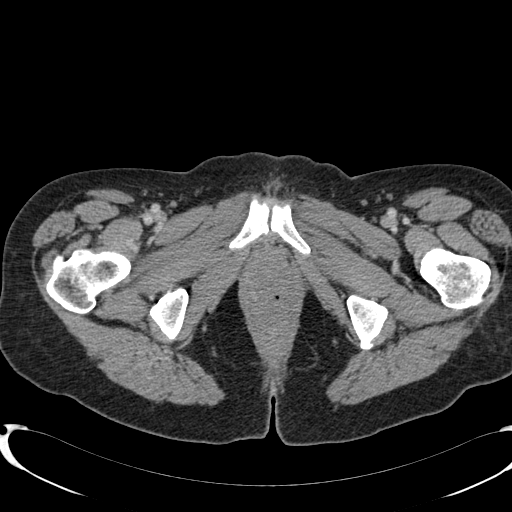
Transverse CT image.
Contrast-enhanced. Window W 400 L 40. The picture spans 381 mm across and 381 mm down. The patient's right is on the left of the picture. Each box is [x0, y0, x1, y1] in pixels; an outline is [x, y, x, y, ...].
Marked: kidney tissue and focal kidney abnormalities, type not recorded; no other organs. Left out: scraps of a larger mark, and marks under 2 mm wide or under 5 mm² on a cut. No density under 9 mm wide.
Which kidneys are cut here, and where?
No kidney is on this slice, which lies about 19 cm below the level of the kidneys.
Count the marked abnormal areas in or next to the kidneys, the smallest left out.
None.